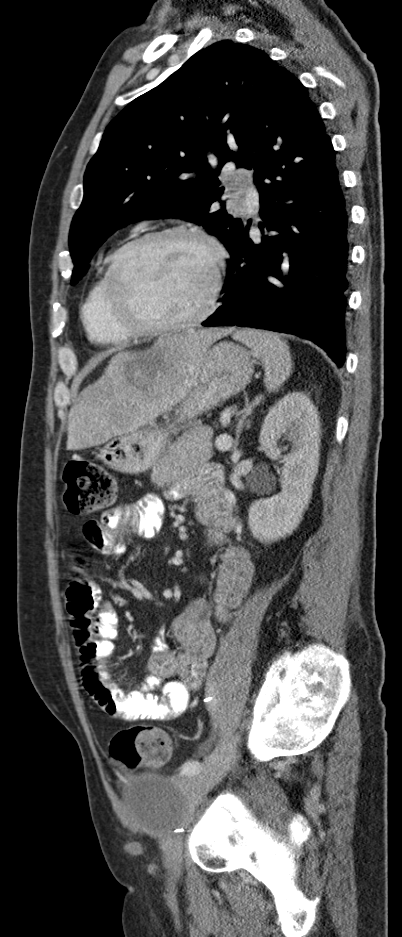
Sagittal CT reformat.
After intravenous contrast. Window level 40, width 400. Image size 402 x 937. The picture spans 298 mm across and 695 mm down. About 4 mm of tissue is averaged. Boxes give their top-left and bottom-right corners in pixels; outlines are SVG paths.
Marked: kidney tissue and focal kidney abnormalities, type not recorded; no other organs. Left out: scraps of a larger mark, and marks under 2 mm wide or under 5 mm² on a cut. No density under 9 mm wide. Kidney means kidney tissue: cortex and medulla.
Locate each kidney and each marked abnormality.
Left kidney x1=249 y1=390 x2=323 y2=543.
The left kidney shows no marked abnormality here.